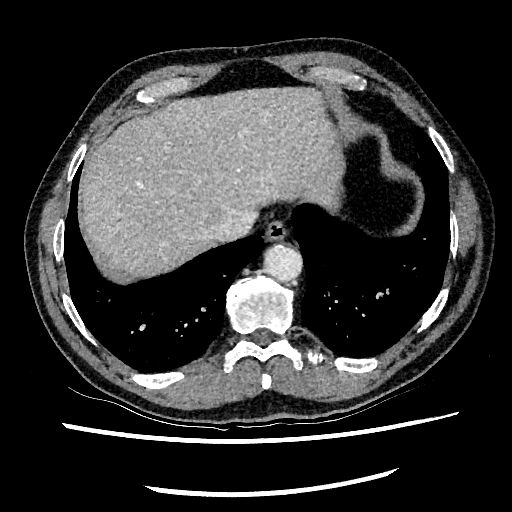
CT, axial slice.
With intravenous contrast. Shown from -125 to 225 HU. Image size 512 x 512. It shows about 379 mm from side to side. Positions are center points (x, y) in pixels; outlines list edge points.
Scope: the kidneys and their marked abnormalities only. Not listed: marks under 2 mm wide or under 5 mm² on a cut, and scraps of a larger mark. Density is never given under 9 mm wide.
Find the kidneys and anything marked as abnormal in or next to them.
This slice is about 6 cm above the level of the kidneys and shows no kidney.